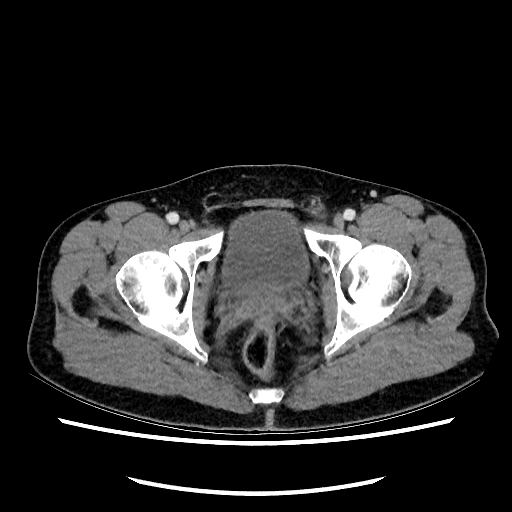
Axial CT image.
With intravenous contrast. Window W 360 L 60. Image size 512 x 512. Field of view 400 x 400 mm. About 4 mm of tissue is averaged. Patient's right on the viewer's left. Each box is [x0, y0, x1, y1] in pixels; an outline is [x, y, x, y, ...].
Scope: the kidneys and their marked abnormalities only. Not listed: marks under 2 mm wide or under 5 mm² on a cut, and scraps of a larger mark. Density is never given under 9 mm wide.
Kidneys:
This slice is about 18 cm below the level of the kidneys and shows no kidney.